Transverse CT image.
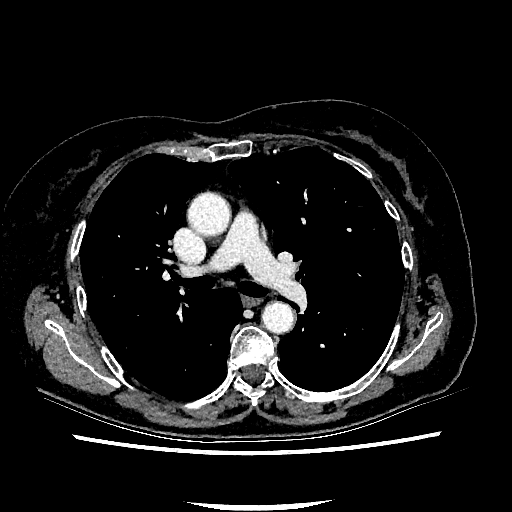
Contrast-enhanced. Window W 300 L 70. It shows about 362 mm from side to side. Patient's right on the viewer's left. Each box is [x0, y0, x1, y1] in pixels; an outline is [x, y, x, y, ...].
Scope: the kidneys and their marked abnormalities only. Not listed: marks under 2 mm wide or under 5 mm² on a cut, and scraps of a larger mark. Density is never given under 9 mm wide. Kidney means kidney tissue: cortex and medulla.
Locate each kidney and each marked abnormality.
The slice lies above the level of the kidneys, by about 16 cm; no kidney tissue is cut.